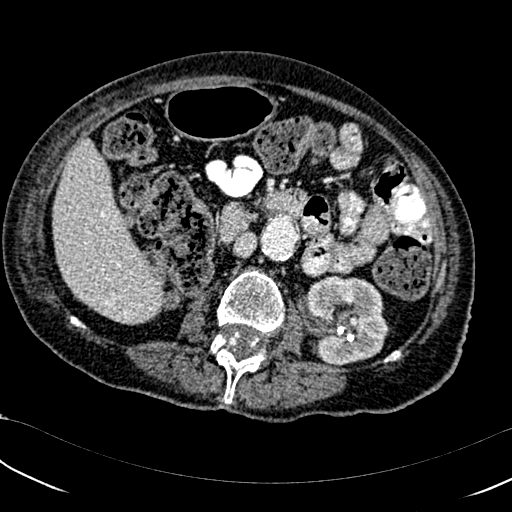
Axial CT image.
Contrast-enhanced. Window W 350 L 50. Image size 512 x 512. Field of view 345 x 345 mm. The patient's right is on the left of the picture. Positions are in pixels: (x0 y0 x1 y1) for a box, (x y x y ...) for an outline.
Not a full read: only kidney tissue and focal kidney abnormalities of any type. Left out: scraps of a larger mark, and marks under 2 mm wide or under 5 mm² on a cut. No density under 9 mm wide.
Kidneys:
The right kidney is absent. Left kidney tissue: (306 275 389 367).